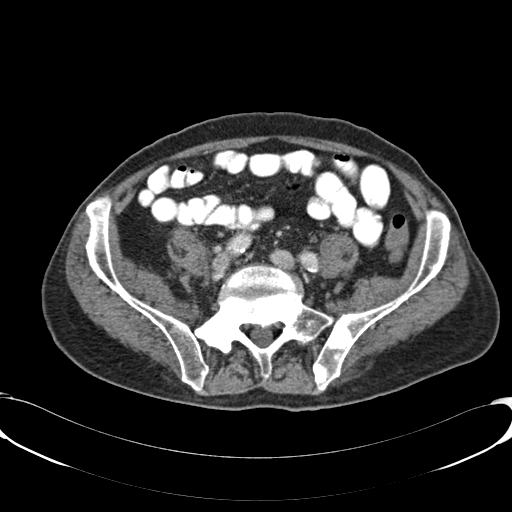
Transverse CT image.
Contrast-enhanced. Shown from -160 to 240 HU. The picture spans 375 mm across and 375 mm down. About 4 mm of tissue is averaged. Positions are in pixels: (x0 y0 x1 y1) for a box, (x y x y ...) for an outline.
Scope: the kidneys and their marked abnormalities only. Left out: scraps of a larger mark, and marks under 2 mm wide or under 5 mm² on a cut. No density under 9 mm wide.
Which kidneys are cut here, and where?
No kidney is on this slice, which lies about 7 cm below the level of the kidneys.
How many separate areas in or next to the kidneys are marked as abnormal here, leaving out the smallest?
None.